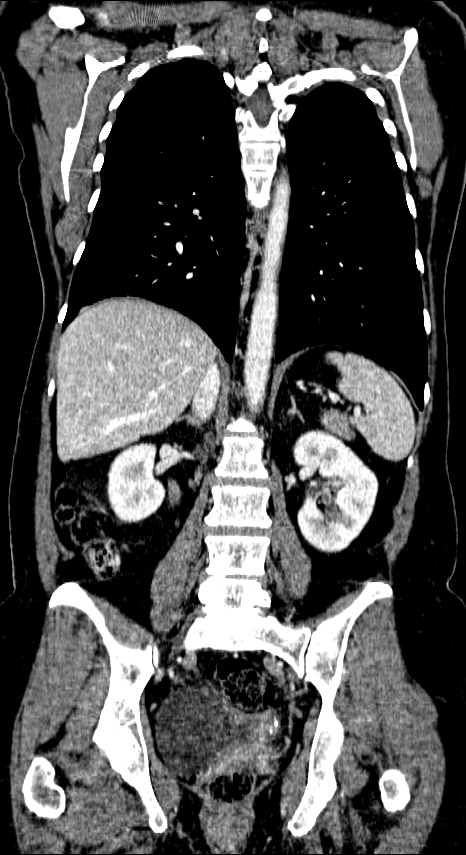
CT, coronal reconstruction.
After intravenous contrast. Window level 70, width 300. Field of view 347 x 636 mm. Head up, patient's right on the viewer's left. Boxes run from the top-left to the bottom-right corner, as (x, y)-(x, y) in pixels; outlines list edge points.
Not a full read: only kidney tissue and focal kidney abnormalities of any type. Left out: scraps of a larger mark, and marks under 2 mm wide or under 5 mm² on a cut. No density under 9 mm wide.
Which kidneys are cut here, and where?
Right kidney tissue: outline (144, 443) (152, 445) (155, 448) (153, 477) (159, 482) (161, 482) (164, 488) (164, 496) (159, 508) (149, 518) (142, 522) (123, 522) (116, 516) (115, 511) (111, 506) (110, 499) (108, 497) (108, 476) (110, 474) (112, 462) (119, 454) (133, 445) (141, 445). Left kidney tissue: outline (312, 429) (317, 429) (324, 433) (330, 433) (338, 438) (340, 441) (344, 442) (372, 470) (373, 473) (377, 476) (378, 480) (377, 498) (374, 503) (372, 513) (368, 519) (368, 522) (360, 534) (352, 541) (349, 546) (344, 550) (337, 550) (335, 552) (319, 550) (315, 546) (313, 546) (305, 538) (298, 522) (299, 511) (306, 498) (317, 498) (319, 506) (325, 512) (332, 512) (336, 510) (338, 507) (335, 501) (335, 496) (342, 483) (341, 482) (331, 482) (328, 478) (323, 478) (317, 468) (302, 468) (296, 465) (294, 459) (295, 443) (303, 433) (306, 433).
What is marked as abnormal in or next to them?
No lesion is recorded in either kidney on this cut.